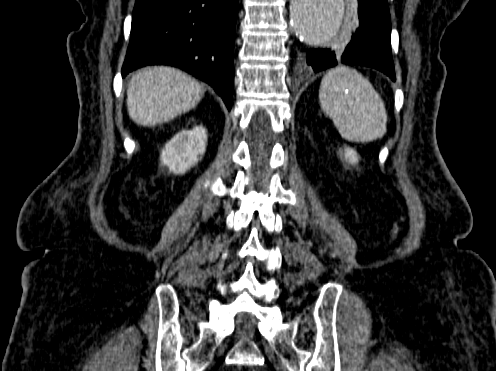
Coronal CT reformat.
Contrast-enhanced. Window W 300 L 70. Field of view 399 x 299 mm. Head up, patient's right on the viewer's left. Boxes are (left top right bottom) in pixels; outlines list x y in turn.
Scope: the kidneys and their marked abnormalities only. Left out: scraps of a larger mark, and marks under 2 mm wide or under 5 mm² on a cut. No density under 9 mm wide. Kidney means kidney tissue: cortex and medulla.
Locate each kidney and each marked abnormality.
Right kidney tissue: outline (198 125 204 127 206 130 206 147 204 155 198 155 196 157 200 159 199 162 191 166 186 171 180 173 171 172 162 161 162 151 164 145 170 138 180 131 190 130). The left renal parenchyma is at (341 145 361 166).
[{"finding": "focal lesion", "kidney": "right", "site": "lateral part", "size": "11 by 10 mm", "density": "attenuation near 0 HU, hypodense to the adjacent parenchyma (125 HU)", "location": "(156 163 171 176)"},
{"finding": "focal lesion", "kidney": "right", "notes": "under 5 mm on this cut", "location": "(195 154 203 159)"}]
No focal lesion is recorded in the left kidney on this cut.